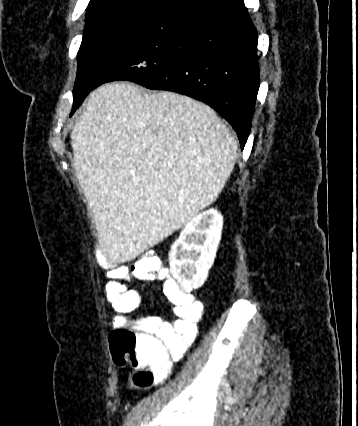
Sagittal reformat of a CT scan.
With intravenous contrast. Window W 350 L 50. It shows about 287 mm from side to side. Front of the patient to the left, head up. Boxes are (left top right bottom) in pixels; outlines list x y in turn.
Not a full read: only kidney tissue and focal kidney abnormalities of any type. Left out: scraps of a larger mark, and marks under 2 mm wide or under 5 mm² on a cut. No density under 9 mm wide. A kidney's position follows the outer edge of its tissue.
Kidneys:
Right kidney (167 208 226 295).